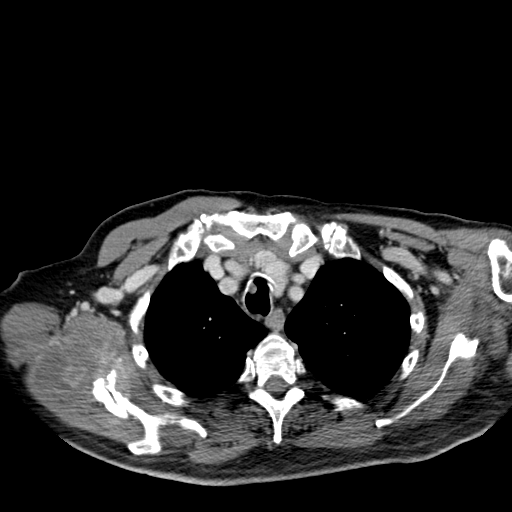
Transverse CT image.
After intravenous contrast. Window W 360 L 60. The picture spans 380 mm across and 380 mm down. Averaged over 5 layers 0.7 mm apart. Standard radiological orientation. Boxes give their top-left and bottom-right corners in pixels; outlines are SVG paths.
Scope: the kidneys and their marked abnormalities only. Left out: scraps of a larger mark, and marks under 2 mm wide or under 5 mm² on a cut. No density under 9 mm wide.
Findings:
No kidney is on this slice, which lies roughly 23 cm above the level of the kidney.